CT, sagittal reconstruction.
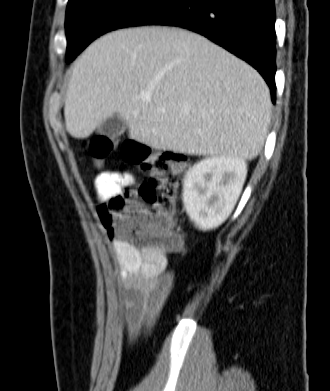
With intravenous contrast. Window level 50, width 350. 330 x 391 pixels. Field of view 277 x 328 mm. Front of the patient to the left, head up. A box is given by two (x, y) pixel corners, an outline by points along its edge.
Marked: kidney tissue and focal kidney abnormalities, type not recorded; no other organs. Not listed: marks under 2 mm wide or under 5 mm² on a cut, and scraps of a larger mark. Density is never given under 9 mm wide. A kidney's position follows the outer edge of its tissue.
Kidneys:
Right kidney tissue: outline (211, 156) (238, 157) (245, 161) (247, 172) (246, 179) (241, 185) (241, 192) (239, 194) (239, 197) (229, 217) (217, 228) (203, 231) (194, 225) (185, 211) (182, 200) (182, 192) (184, 178) (189, 168).
No focal abnormality is marked in the right kidney on this image.